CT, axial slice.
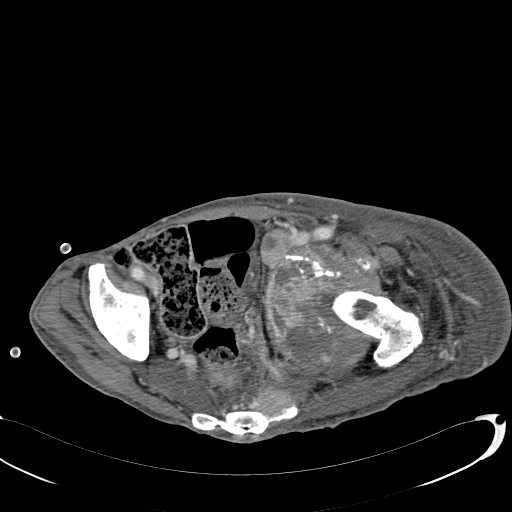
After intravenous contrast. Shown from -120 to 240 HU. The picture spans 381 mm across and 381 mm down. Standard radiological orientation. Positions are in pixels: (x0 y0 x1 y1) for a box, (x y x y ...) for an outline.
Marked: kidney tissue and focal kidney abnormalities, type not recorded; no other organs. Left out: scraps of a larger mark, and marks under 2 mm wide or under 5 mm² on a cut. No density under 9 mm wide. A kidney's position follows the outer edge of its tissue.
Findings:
The slice lies below the level of the kidney, by roughly 9 cm; no kidney tissue is cut.